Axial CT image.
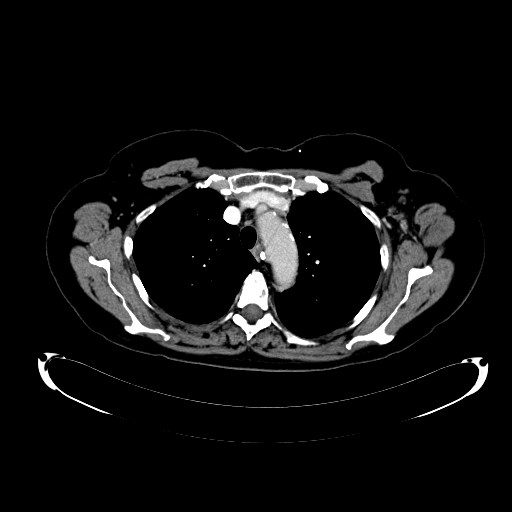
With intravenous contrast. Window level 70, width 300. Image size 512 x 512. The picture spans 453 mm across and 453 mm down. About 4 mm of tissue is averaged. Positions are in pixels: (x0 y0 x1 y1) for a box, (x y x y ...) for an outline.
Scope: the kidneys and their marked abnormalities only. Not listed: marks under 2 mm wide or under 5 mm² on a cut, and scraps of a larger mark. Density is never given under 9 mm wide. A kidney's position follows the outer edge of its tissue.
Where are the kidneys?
The slice lies above the level of the kidneys, by roughly 21 cm; no kidney tissue is cut.
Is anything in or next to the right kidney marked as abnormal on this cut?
No.
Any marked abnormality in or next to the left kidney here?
No.